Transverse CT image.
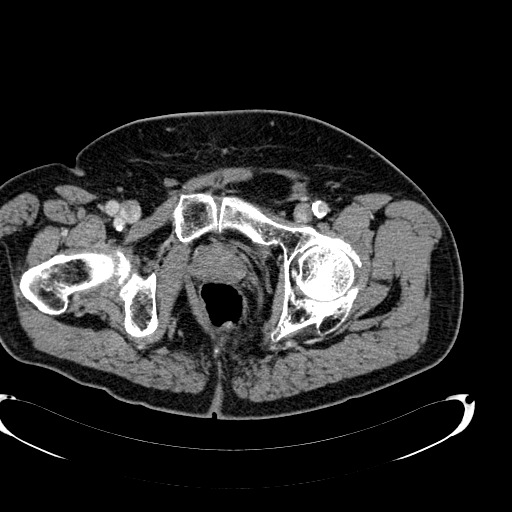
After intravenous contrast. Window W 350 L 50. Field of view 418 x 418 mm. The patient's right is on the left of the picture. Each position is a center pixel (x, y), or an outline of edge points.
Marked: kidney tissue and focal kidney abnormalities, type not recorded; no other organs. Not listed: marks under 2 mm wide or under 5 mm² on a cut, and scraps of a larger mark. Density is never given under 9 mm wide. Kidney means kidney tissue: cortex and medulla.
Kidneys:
The slice lies below the level of the kidneys, by roughly 16 cm; no kidney tissue is cut.